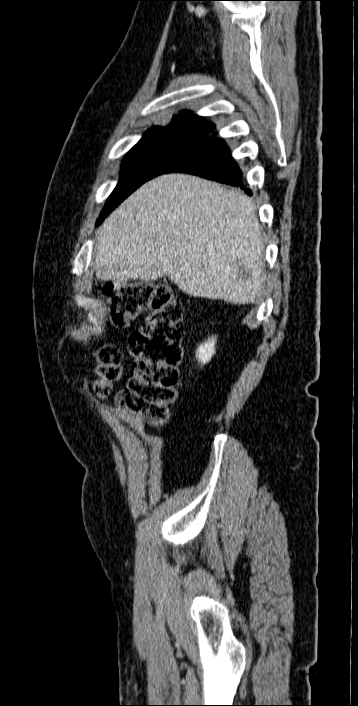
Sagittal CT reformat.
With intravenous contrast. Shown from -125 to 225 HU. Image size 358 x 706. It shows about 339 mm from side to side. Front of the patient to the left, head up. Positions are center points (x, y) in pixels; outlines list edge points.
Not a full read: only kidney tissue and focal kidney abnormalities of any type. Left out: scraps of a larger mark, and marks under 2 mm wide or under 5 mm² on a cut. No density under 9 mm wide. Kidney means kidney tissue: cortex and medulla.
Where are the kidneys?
Right kidney tissue: outline (208, 339) (213, 339) (213, 356) (207, 361) (203, 362) (199, 360) (197, 356) (197, 351) (199, 345) (203, 342) (205, 342).
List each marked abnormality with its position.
The right kidney shows no marked lesion here.